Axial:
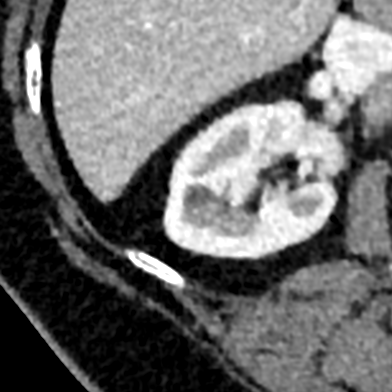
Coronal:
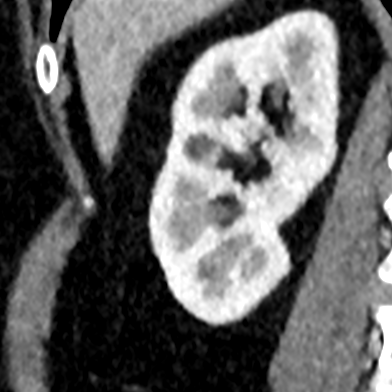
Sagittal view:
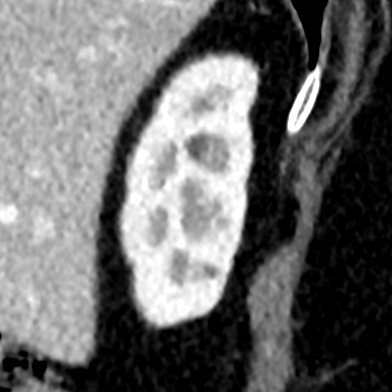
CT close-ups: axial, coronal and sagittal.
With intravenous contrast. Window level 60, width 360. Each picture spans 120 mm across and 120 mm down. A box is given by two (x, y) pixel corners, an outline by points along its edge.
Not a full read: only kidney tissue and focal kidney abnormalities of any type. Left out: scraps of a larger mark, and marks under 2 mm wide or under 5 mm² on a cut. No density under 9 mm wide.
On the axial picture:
Right kidney tissue: outline (276, 102) (289, 102) (301, 107) (309, 121) (319, 127) (329, 129) (340, 140) (341, 159) (326, 172) (331, 178) (331, 184) (336, 197) (336, 207) (333, 212) (328, 213) (328, 216) (317, 231) (307, 236) (301, 242) (287, 245) (282, 248) (281, 252) (265, 254) (256, 259) (214, 257) (175, 244) (163, 229) (162, 214) (172, 194) (172, 184) (178, 169) (178, 163) (184, 151) (204, 134) (224, 124) (237, 111) (247, 106) (265, 107), cut through its middle third.
- The right kidney has an abnormality of 0.8 x 0.7 cm, lateral part, at (181, 184)-(210, 209).
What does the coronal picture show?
Right kidney tissue: outline (305, 9) (321, 12) (338, 31) (338, 49) (334, 64) (334, 79) (336, 83) (335, 154) (331, 164) (311, 192) (294, 214) (278, 229) (287, 254) (286, 267) (281, 277) (240, 316) (225, 322) (212, 322) (194, 315) (172, 290) (168, 278) (154, 253) (150, 234) (152, 194) (167, 162) (178, 91) (201, 58) (225, 38) (246, 35) (291, 12).
- The right kidney has an abnormality of 0.8 x 0.6 cm, lateral middle third, at (181, 132)-(211, 159).
- 0.8 x 0.7 cm abnormality of the right kidney, lower third, at (196, 257)-(222, 284).
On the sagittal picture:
Right kidney tissue: outline (201, 62) (242, 62) (254, 69) (258, 76) (256, 93) (251, 101) (250, 109) (245, 119) (246, 126) (250, 132) (251, 158) (246, 182) (246, 214) (242, 238) (224, 292) (212, 308) (202, 316) (187, 317) (178, 322) (157, 322) (143, 308) (138, 293) (136, 275) (127, 252) (127, 226) (124, 219) (128, 188) (127, 173) (141, 145) (146, 127) (175, 77) (181, 71).
- 0.8 x 0.6 cm abnormality of the right kidney, at (183, 132)-(211, 159).
- Right renal abnormality, at (201, 265)-(217, 279); seen only at its margin on this cut.
Axial (181, 184)-(210, 209), coronal (181, 132)-(211, 159) and sagittal (183, 132)-(211, 159) show the same abnormality: right kidney, lateral middle third, 8 x 7 x 7 mm (transverse x AP x craniocaudal).